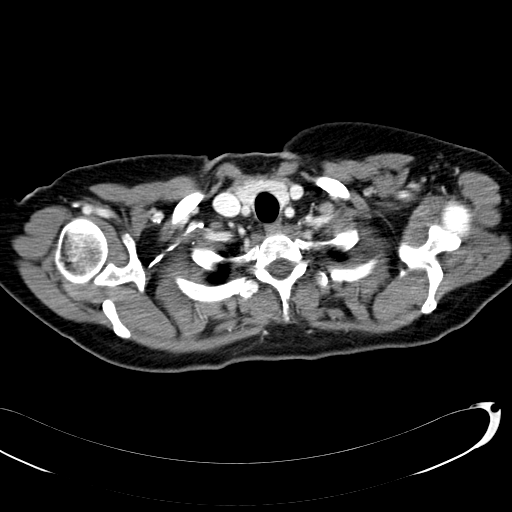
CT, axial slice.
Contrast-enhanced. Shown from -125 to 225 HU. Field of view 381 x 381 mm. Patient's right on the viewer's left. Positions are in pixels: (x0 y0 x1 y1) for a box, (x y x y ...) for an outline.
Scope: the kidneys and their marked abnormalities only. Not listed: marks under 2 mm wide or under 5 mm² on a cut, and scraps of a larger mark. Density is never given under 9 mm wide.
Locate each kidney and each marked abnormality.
This slice is roughly 26 cm above the level of the kidneys and shows no kidney.